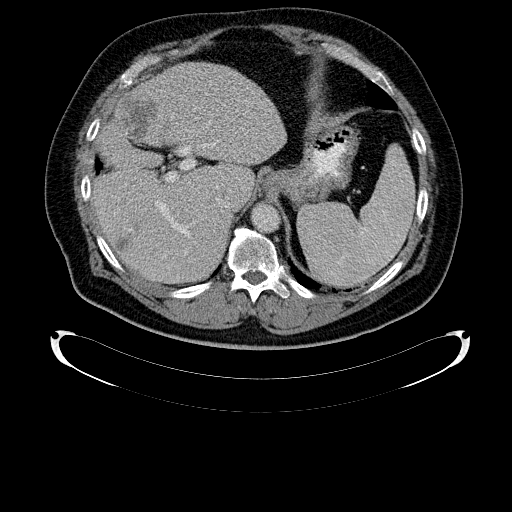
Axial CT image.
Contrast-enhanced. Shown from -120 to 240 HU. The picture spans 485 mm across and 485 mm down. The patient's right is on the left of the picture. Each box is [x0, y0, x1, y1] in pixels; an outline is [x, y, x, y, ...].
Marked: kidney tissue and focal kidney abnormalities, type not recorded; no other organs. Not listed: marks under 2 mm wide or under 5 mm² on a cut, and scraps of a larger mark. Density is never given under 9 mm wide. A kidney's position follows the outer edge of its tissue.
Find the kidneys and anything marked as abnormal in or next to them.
This slice is roughly 3 cm above the level of the kidneys and shows no kidney.